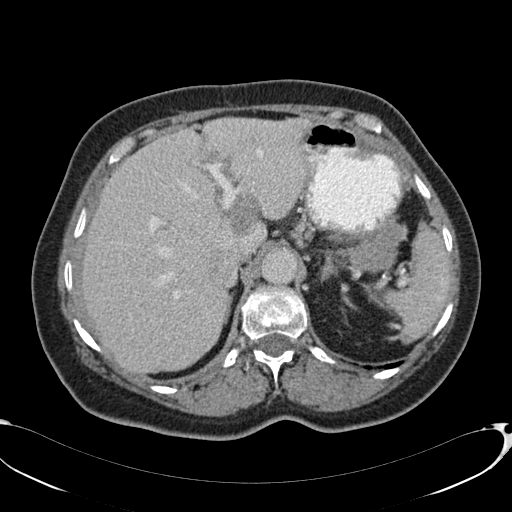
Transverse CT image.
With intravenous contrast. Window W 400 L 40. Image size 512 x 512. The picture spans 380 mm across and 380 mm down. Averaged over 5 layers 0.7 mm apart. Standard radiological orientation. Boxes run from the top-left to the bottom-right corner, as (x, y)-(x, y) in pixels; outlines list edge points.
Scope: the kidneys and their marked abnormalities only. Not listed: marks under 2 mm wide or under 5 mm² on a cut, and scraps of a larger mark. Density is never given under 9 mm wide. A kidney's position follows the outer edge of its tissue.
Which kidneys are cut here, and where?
The slice lies above the level of the kidneys, by less than 3 cm; no kidney tissue is cut.
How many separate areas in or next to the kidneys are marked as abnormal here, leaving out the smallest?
None.